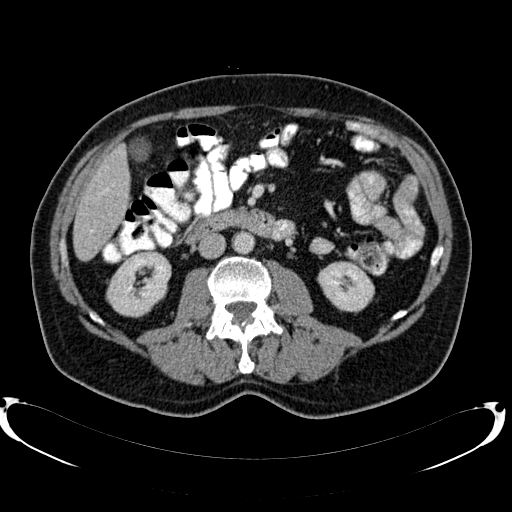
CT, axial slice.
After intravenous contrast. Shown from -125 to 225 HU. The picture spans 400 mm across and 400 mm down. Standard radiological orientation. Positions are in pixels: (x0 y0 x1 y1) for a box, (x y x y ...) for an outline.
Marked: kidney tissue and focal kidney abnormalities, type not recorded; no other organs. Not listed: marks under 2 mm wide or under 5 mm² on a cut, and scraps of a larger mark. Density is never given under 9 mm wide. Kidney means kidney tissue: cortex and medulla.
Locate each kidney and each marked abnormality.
Right kidney (106 250 173 318); the slice crosses its lower pole. Left kidney tissue: (316 260 375 314); the slice crosses its lower pole.
No lesion is recorded in either kidney on this cut.